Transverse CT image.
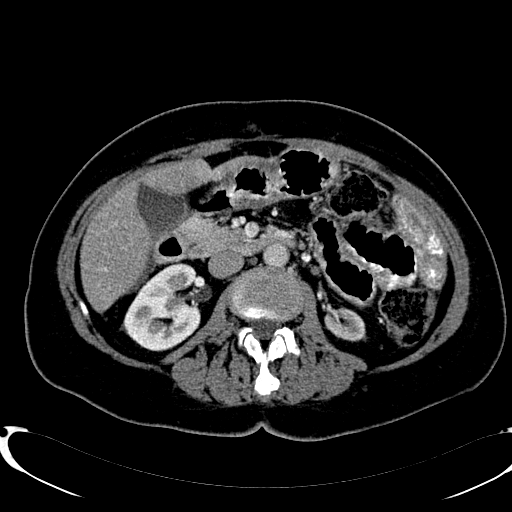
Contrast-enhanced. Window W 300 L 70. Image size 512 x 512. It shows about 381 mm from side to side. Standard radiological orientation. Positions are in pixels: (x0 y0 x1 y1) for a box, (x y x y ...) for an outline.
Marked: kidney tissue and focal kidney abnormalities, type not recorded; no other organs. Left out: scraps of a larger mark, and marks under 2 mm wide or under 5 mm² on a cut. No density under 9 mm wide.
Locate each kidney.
Right kidney (122 263 202 353), cut through its interpolar region. Left kidney (323 307 368 343), cut through its lower pole.
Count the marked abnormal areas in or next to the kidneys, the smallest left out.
None.
No focal abnormality is recorded in either kidney on this cut.